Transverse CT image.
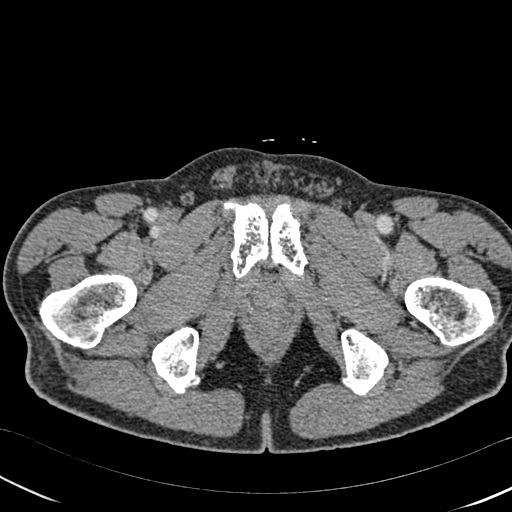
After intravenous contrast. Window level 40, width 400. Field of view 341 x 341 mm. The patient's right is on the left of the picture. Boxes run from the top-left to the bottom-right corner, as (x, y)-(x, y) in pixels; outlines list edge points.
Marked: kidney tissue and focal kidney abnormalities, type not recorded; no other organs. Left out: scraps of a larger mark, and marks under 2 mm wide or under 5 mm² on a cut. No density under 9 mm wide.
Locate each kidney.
No kidney is on this slice, which lies about 22 cm below the level of the kidneys.
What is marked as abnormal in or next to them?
None.